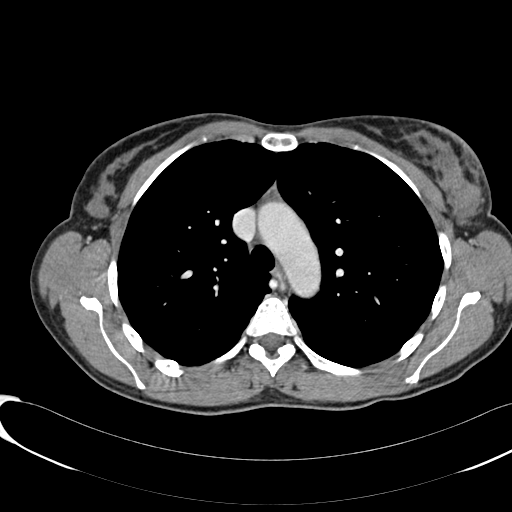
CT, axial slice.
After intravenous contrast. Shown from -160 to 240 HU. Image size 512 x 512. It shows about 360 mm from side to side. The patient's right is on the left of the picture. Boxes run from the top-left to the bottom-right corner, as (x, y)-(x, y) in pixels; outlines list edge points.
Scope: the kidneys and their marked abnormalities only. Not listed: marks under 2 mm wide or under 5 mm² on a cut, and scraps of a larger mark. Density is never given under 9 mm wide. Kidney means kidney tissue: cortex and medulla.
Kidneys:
No kidney is on this slice, which lies about 16 cm above the level of the kidneys.